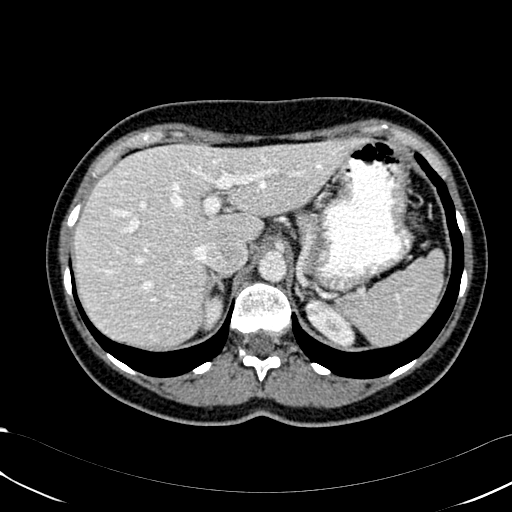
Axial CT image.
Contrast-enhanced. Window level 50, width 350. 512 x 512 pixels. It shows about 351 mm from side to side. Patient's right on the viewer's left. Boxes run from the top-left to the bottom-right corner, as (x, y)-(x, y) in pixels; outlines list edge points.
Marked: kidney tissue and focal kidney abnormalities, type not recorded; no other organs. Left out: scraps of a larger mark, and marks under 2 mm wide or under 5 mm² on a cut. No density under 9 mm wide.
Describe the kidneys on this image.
Right kidney tissue: outline (217, 294) (221, 295) (224, 299) (223, 314) (217, 326) (212, 330) (207, 330) (203, 326) (203, 321) (206, 315) (205, 305) (210, 298), at the level of its upper pole. Left kidney tissue: outline (311, 302) (322, 303) (335, 309) (351, 327) (355, 335) (354, 342) (350, 345) (344, 346) (334, 344) (313, 327) (308, 320) (306, 311) (308, 304), cut through its upper pole.
No lesion is recorded in either kidney on this cut.